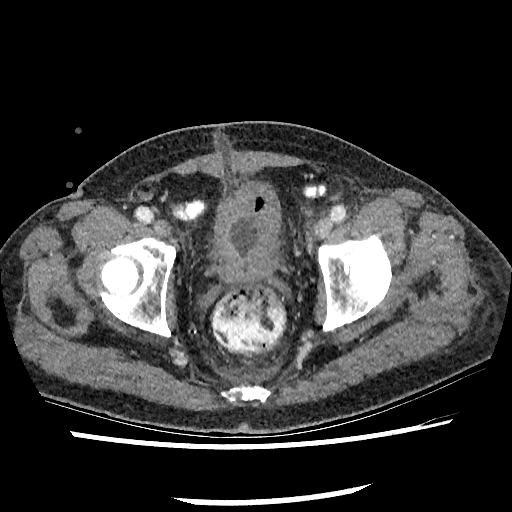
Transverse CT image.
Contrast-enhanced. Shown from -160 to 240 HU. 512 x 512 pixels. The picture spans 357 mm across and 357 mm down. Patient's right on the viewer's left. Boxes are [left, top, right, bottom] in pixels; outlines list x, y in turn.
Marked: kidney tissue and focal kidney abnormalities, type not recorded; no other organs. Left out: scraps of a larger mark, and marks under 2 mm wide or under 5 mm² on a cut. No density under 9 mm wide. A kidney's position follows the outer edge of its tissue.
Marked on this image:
No kidney is on this slice, which lies about 9 cm below the level of the kidneys.